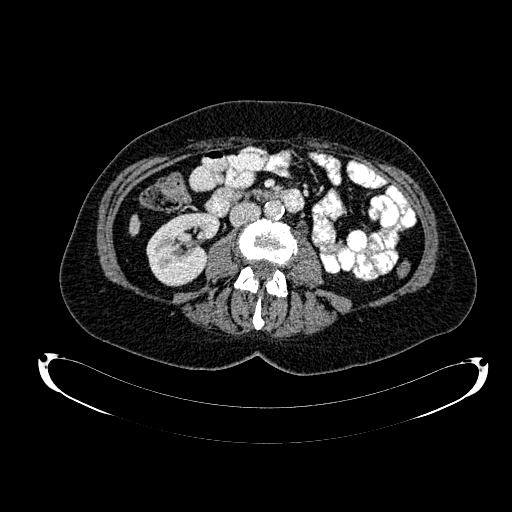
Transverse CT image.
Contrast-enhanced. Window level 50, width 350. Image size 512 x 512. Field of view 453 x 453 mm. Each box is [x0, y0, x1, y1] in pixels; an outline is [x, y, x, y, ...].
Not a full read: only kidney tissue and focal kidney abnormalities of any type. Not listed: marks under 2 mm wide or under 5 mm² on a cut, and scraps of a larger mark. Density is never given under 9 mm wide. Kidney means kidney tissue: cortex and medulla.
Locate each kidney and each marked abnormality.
Right kidney tissue: [145, 212, 222, 288], at the level of its middle third. The left kidney is not seen on this cut.
No focal lesion is recorded in the right kidney on this cut.